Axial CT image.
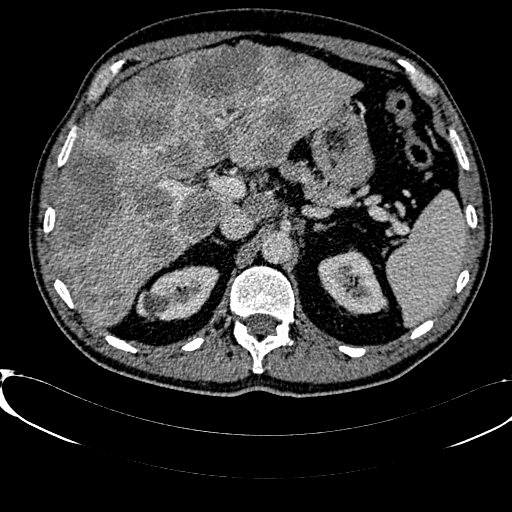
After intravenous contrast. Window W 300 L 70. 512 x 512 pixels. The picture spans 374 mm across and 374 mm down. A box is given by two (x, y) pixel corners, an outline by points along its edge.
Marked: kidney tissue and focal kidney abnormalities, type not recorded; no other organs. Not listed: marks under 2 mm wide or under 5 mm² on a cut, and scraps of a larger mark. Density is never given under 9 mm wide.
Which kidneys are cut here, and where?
Right kidney tissue: outline (190, 267) (209, 267) (214, 268) (218, 272) (218, 279) (216, 280) (214, 289) (211, 291) (209, 297) (204, 302) (204, 304) (194, 314) (186, 318) (173, 320) (153, 318) (152, 317) (155, 312) (163, 312) (171, 301) (168, 297) (160, 297) (155, 294) (150, 294) (144, 299) (143, 305) (148, 316) (141, 315) (138, 312) (138, 303) (140, 302) (142, 294) (148, 292) (160, 278) (162, 278) (164, 275) (170, 274) (171, 272) (185, 270) (186, 268), at the level of its upper third. Left kidney tissue: outline (348, 252) (359, 253) (370, 263) (376, 281) (381, 286) (383, 295) (385, 296) (386, 305) (382, 311) (374, 313) (355, 313) (349, 311) (348, 309) (338, 304) (335, 301) (335, 299) (324, 289) (322, 280) (320, 279) (319, 275) (320, 263) (328, 259) (329, 257) (343, 255) (344, 253), cut through its upper third.
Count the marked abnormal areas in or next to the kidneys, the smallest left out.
One.
- Lesion of the right kidney, lateral part, 20 x 16 mm, at (142, 293)-(172, 318); average density 20 HU, lower than the kidney tissue beside it (about 110 HU).
No focal abnormality is marked in the left kidney on this image.